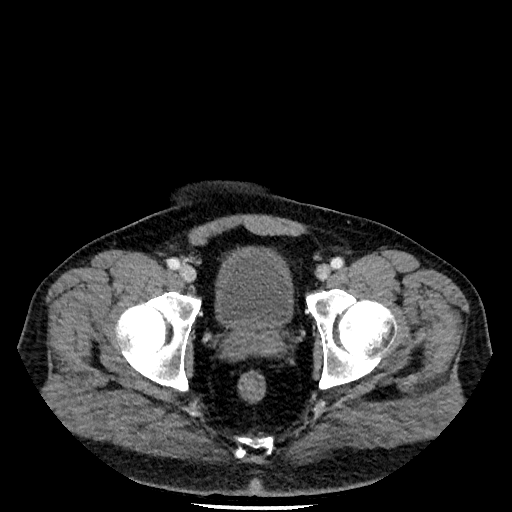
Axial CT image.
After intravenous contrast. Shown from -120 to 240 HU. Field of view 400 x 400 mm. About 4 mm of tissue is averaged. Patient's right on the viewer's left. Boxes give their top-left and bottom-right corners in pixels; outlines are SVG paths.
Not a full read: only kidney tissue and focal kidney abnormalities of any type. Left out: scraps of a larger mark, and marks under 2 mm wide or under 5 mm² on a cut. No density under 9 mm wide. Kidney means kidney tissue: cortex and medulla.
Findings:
The slice lies below the level of the kidney, by about 15 cm; no kidney tissue is cut.